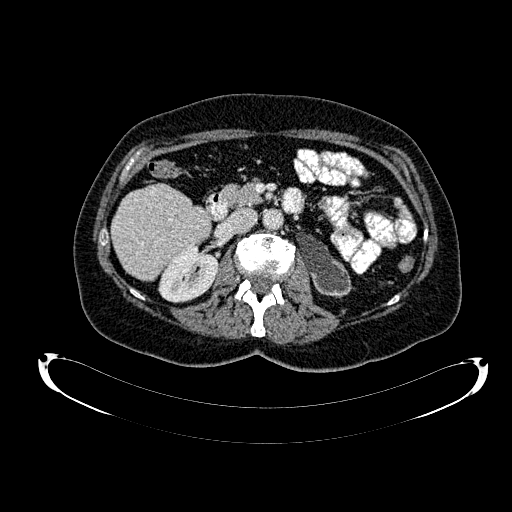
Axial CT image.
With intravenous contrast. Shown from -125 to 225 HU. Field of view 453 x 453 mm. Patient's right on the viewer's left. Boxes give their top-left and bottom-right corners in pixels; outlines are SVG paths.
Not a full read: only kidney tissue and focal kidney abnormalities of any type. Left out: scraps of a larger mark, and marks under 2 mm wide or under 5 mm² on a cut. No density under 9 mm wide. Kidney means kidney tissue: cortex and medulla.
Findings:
Right kidney tissue: outline M191 246H197L198 251L200 253L209 254L217 260L218 270L215 279L205 293L198 297H195L193 300L183 302L167 301L159 292L160 280L162 279L165 270L172 261L176 257H178L184 250H187Z; the slice crosses its upper third. Left kidney tissue: outline M337 263L342 264L346 268L350 276L351 291L345 296H333L322 293L315 287L313 283L312 274H315L317 282L322 287L330 290H340L346 283V277L345 274L337 266Z; the slice crosses its lower third.
No focal abnormality is marked in either kidney on this image.